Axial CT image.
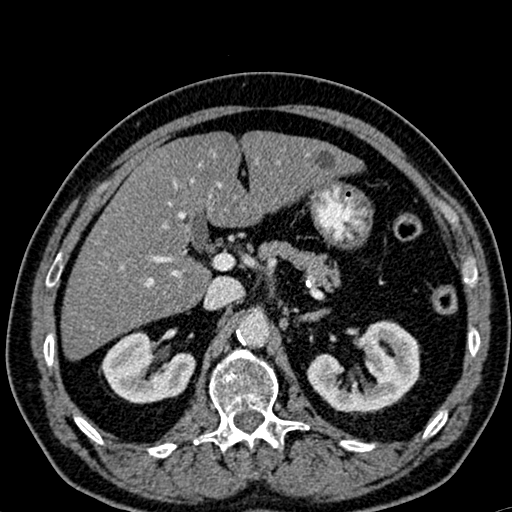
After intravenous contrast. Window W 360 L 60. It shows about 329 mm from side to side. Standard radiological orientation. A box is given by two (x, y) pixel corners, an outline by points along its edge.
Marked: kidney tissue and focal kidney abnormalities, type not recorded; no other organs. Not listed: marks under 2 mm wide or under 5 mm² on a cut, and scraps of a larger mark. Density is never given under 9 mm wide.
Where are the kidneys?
The right renal parenchyma is at (102, 333)-(196, 405), cut through its mid portion. Left kidney (304, 320)-(422, 413).
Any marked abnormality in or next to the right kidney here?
No. No lesion is recorded in the right kidney on this cut.
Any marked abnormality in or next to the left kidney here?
No. No lesion is recorded in the left kidney on this cut.